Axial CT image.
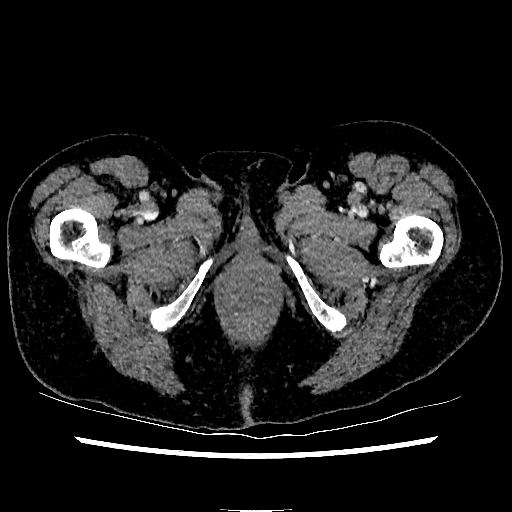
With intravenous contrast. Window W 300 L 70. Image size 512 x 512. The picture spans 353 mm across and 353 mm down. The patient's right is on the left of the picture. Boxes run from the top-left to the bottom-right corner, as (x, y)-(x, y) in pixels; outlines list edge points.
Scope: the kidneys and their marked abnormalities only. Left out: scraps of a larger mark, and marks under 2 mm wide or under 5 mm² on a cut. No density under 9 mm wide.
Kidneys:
No kidney is on this slice, which lies about 21 cm below the level of the kidneys.